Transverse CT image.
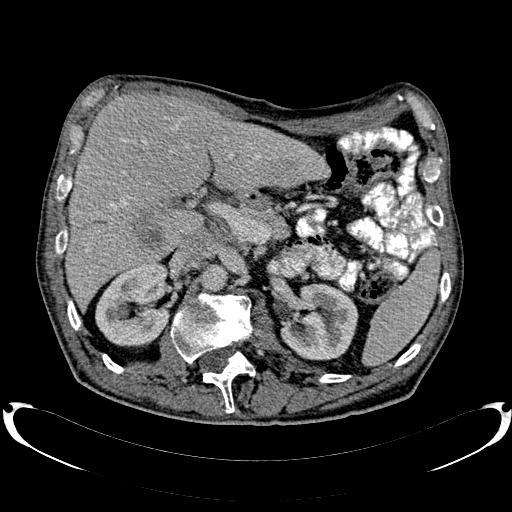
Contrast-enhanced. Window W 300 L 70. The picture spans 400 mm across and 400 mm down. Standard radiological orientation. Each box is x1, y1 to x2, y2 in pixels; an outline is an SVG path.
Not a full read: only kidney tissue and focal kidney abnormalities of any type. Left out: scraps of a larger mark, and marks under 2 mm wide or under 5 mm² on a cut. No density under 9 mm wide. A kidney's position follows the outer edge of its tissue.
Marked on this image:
Right kidney tissue: outline M152 262H157L158 264L164 265L166 268V294L163 298L153 302L152 307L156 308L157 310H160L161 308H164L168 311V323L166 324L165 328L161 331L160 334L147 344H142L141 346H120L119 344H114L105 337V335L101 332L99 326L96 324L95 314L97 303L99 302L102 293L105 291V289L120 274L124 273L127 270L136 268L137 266L151 264Z, cut through its mid portion. Left kidney tissue: outline M312 284H326L330 285L331 287L339 289L341 292L347 294L357 307L358 319L352 342L349 345L347 351L338 358H331L330 360H308L307 358H303L297 355L284 342L282 335L280 334V330L282 329L285 323L291 324L295 329L301 330L302 326L300 324V320L303 316H306L310 312H316L317 315L325 323L328 320L329 313L327 311L320 307H317L310 311V308L306 305V303L301 300V289L306 285Z; the slice crosses its mid portion.
No focal abnormality is marked in either kidney on this image.